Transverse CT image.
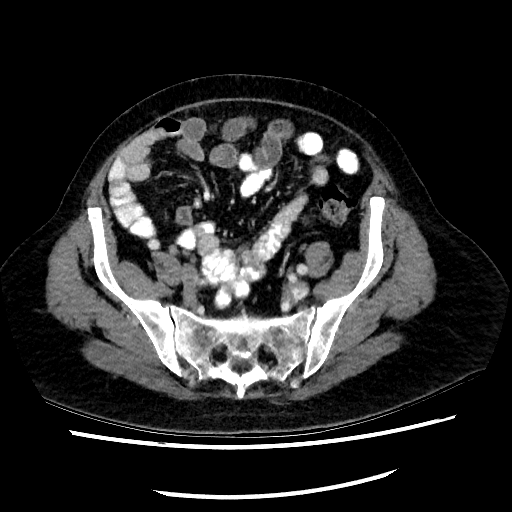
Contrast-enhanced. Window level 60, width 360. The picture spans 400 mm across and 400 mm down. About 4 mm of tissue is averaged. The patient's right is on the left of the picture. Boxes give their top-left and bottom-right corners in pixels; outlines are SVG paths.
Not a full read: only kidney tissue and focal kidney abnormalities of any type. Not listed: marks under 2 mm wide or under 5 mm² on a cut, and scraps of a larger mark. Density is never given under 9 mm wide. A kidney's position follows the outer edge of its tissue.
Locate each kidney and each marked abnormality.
This slice is about 6 cm below the level of the kidneys and shows no kidney.